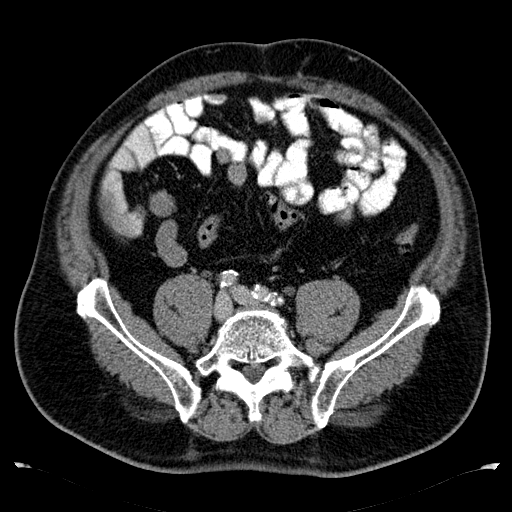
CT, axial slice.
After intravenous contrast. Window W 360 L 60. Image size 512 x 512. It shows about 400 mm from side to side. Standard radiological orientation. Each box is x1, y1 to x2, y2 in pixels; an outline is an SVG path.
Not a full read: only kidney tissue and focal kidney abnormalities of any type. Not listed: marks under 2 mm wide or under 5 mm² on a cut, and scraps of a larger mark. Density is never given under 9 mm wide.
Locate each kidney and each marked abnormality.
The slice lies below the level of the kidneys, by about 6 cm; no kidney tissue is cut.